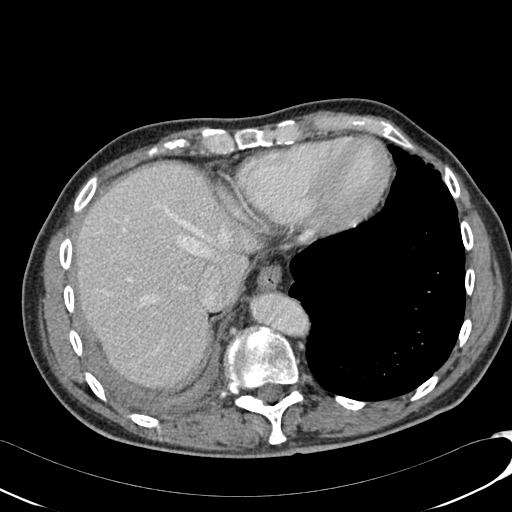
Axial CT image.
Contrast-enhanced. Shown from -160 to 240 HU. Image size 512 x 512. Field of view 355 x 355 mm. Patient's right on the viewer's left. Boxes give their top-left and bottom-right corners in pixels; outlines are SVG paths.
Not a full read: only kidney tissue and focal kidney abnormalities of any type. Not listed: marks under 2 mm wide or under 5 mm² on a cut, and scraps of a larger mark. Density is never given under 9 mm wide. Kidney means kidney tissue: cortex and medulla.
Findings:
The slice lies above the level of the kidneys, by roughly 4 cm; no kidney tissue is cut.